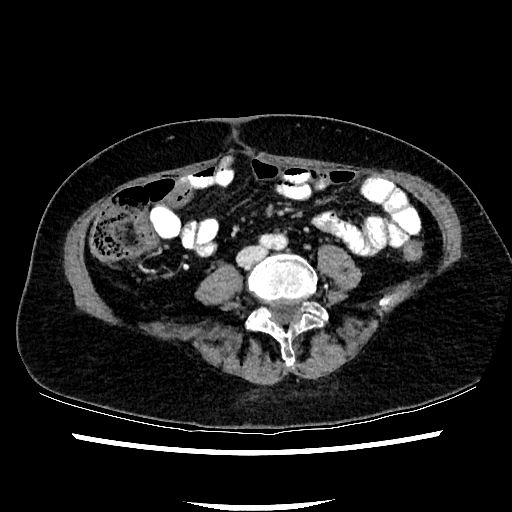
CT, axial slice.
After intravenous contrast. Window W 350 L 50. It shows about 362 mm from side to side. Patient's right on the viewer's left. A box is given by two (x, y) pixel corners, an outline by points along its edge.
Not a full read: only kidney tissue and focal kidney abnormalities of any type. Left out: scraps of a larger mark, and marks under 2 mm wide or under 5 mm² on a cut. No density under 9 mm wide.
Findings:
No kidney is on this slice, which lies less than 3 cm below the level of the kidneys.